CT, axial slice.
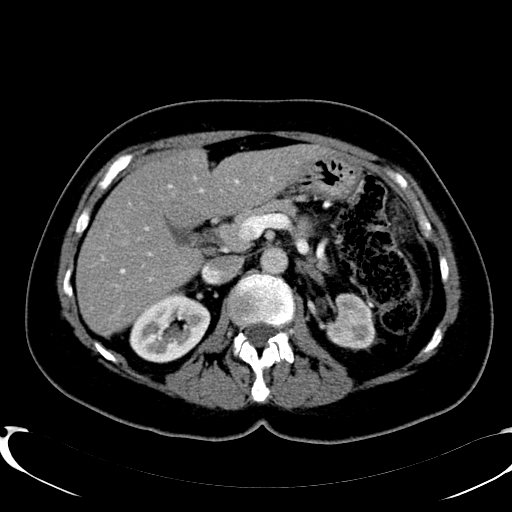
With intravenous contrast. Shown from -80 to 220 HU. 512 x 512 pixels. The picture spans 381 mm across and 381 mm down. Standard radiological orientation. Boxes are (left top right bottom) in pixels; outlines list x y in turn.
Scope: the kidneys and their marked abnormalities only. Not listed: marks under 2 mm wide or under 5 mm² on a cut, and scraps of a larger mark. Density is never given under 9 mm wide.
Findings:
Right kidney (128 292 212 365). Left kidney tissue: (323 291 377 351); the slice crosses its interpolar region.
No focal lesion is recorded in either kidney on this cut.